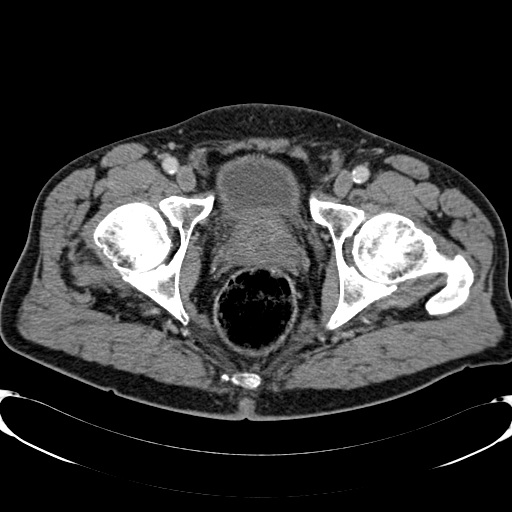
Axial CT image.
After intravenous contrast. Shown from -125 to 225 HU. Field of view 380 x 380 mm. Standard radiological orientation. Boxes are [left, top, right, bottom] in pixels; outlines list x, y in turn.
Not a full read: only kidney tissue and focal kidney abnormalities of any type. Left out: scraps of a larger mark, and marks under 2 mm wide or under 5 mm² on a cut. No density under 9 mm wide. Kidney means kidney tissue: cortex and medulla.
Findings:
No kidney is on this slice, which lies roughly 17 cm below the level of the kidneys.